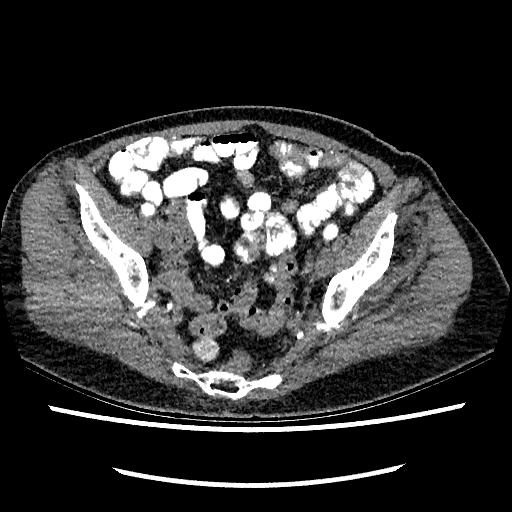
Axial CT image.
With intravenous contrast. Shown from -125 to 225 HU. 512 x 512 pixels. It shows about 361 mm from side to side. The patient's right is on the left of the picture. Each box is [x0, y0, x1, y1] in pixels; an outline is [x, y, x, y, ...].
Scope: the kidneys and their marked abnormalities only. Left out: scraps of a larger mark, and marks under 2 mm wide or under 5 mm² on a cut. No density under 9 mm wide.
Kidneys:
The slice lies below the level of the kidneys, by roughly 8 cm; no kidney tissue is cut.